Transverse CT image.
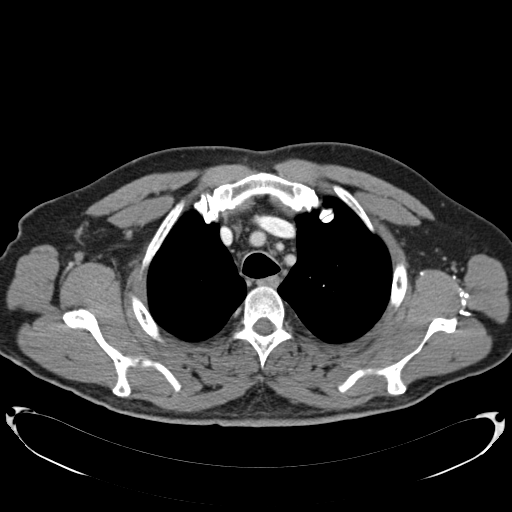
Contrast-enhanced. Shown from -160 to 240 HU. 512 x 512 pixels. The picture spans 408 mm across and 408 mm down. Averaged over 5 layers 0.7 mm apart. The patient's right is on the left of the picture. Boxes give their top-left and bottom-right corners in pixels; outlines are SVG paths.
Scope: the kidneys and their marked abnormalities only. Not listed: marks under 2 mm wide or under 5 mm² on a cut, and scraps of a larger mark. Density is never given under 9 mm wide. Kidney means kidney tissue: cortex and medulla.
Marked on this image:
The slice lies above the level of the kidneys, by about 26 cm; no kidney tissue is cut.